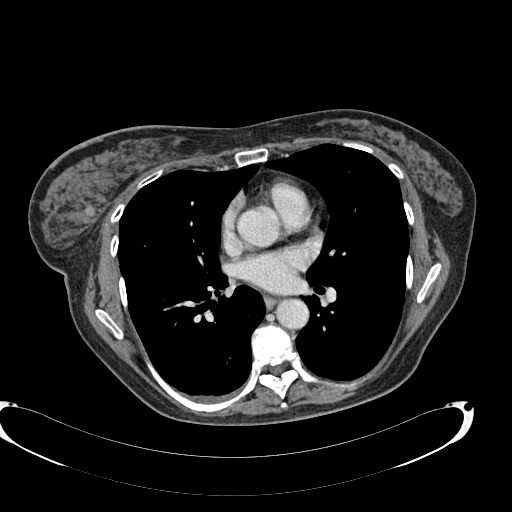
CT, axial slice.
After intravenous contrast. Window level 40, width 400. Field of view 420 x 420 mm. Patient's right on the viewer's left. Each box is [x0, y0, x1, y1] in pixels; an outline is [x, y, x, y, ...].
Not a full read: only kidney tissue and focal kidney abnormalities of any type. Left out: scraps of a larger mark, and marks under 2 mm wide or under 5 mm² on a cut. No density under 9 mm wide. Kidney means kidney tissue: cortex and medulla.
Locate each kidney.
The slice lies above the level of the kidneys, by roughly 12 cm; no kidney tissue is cut.
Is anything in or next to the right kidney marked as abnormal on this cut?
No.
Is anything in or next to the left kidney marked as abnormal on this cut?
No.